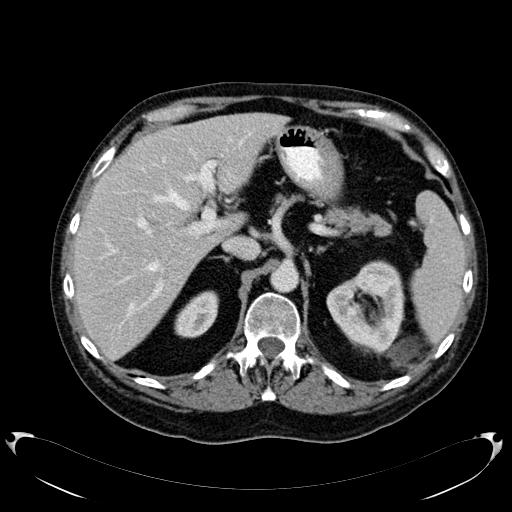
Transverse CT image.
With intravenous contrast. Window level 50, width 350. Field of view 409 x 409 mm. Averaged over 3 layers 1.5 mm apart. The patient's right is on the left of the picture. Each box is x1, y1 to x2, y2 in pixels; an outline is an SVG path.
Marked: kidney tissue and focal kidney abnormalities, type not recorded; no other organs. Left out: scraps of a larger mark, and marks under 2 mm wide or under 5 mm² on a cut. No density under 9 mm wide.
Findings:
Right kidney x1=173 y1=290 x2=220 y2=339; the slice crosses its upper third. Left kidney tissue: outline M371 262L389 263L398 271L403 286V319L398 330L397 337L390 345L393 347L389 354L390 356L376 350L368 349L366 346H361L352 342L334 320L327 306L328 295L332 290L339 286L341 283L352 279L353 277H356L364 266Z.
Focal abnormality of the left kidney, posterolateral part, 28 x 16 mm, at x1=388 y1=337 x2=423 y2=365; average density -5 HU, lower than the kidney tissue beside it (about 120 HU).
The right kidney shows no marked focal abnormality here.